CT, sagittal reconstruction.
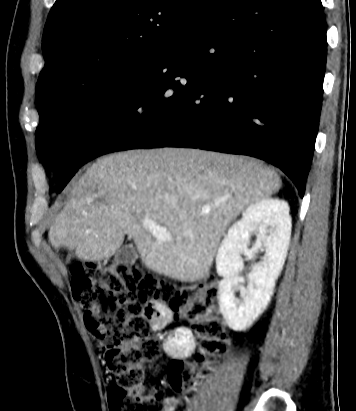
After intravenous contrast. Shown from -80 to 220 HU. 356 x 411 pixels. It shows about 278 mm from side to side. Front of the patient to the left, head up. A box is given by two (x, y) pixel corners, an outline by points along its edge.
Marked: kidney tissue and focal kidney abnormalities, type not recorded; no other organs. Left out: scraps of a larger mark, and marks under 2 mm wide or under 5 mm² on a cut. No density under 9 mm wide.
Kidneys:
Right kidney tissue: outline (266, 200) (283, 200) (287, 203) (289, 207) (289, 213) (292, 218) (292, 230) (289, 240) (287, 257) (266, 308) (258, 319) (248, 328) (244, 331) (236, 331) (227, 322) (221, 309) (221, 304) (219, 302) (218, 283) (223, 278) (217, 272) (216, 269) (217, 257) (219, 250) (222, 247) (222, 243) (227, 237) (232, 225) (249, 208) (259, 202).
No focal lesion is recorded in the right kidney on this cut.